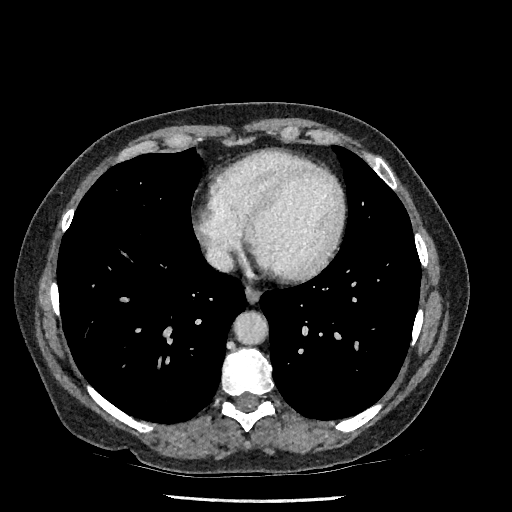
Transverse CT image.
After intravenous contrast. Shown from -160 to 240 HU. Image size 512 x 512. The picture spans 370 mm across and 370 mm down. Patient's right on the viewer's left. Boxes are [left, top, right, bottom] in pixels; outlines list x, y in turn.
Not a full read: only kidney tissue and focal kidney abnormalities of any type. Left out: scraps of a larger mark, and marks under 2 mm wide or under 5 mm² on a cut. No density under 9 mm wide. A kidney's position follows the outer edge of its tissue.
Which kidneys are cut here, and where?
This slice is roughly 8 cm above the level of the kidneys and shows no kidney.
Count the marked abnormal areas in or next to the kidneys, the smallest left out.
None.